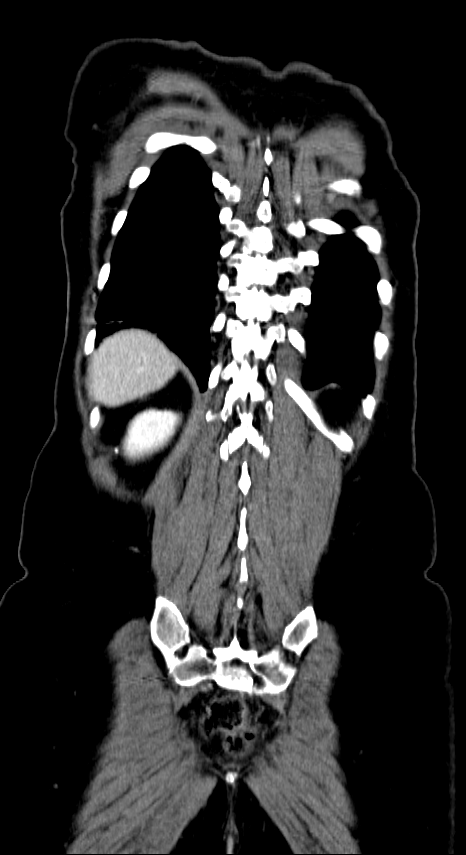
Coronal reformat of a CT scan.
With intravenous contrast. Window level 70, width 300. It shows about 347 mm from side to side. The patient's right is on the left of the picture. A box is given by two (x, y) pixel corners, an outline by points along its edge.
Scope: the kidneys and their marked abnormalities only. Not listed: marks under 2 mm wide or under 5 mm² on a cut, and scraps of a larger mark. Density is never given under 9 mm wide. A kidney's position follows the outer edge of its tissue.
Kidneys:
Right kidney (121, 408)-(180, 460). No left kidney on this image.
No focal abnormality is marked in the right kidney on this image.